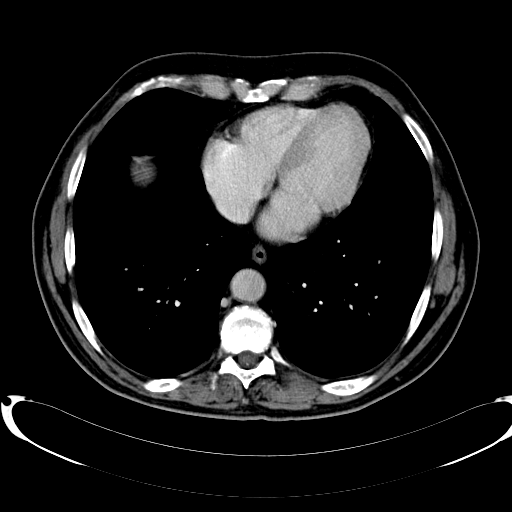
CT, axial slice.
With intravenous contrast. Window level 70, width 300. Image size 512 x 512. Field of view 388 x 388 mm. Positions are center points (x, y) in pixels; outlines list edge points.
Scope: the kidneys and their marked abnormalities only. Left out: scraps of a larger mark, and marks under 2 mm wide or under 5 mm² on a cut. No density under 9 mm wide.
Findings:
This slice is roughly 10 cm above the level of the kidneys and shows no kidney.